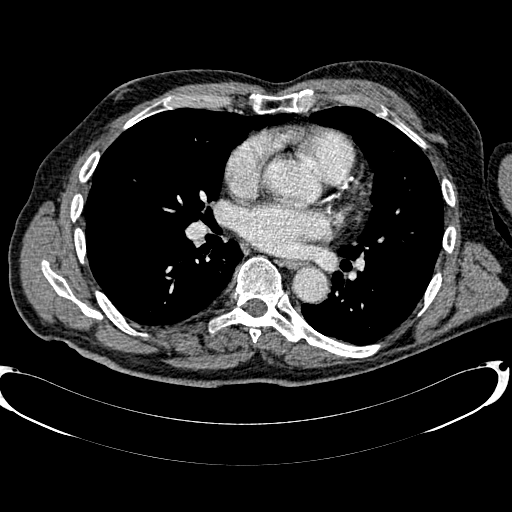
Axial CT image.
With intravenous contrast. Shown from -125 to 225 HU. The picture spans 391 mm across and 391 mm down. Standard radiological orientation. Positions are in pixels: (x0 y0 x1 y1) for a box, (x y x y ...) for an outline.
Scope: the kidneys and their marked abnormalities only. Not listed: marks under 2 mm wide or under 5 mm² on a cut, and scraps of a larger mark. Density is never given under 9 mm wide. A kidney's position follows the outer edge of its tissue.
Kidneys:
The slice lies above the level of the kidneys, by roughly 13 cm; no kidney tissue is cut.